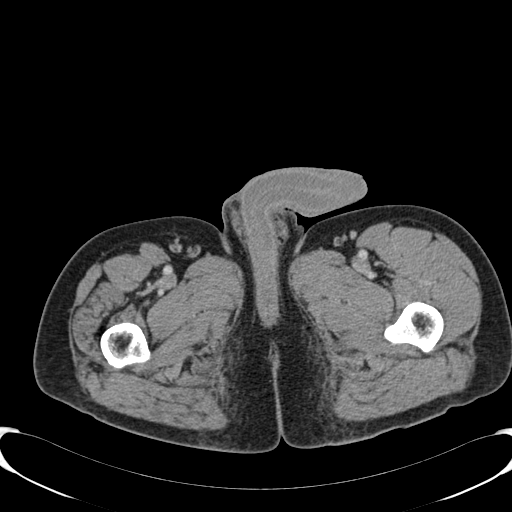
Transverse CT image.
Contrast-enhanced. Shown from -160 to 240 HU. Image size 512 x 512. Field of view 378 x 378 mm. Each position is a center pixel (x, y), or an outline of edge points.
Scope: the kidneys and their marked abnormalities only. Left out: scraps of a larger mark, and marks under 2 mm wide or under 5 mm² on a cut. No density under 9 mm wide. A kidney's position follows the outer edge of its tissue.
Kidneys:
The slice lies below the level of the kidney, by roughly 22 cm; no kidney tissue is cut.